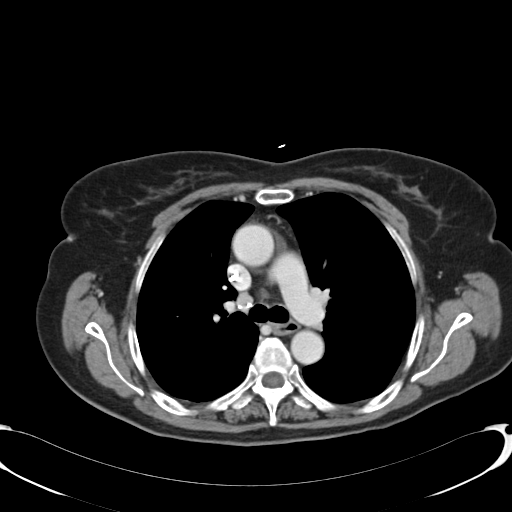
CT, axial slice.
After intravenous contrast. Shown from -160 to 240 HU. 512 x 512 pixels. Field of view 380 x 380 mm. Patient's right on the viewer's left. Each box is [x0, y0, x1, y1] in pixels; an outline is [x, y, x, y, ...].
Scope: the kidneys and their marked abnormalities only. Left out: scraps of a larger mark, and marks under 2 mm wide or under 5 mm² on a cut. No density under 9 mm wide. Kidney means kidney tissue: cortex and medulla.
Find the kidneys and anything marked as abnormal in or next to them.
No kidney is on this slice, which lies roughly 16 cm above the level of the kidneys.